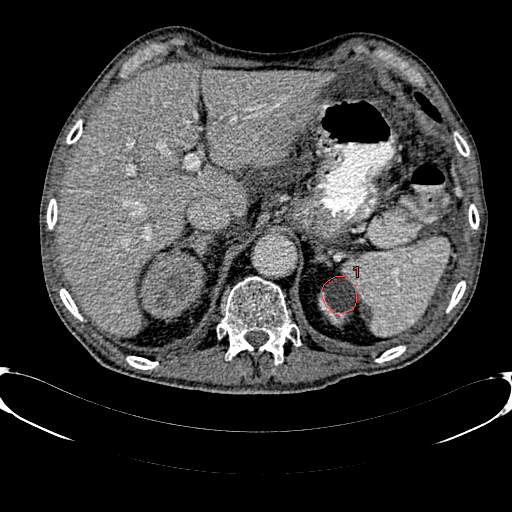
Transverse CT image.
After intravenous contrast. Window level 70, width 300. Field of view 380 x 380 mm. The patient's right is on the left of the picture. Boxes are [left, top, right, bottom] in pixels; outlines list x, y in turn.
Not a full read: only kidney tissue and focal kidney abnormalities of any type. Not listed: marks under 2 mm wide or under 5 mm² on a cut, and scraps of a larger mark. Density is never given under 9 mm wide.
Right kidney tissue: outline [174, 251, 181, 252, 184, 255, 193, 257, 195, 259, 195, 261, 200, 265, 201, 282, 196, 293, 191, 297, 183, 308, 173, 314, 161, 315, 160, 317, 156, 317, 144, 307, 143, 299, 140, 296, 141, 287, 143, 286, 143, 280, 146, 277, 147, 271, 151, 267, 151, 265, 160, 256, 167, 255, 168, 253]. Left kidney tissue: outline [322, 292, 327, 305, 334, 312, 336, 313, 343, 312, 354, 307, 353, 311, 341, 322, 339, 323, 332, 321, 324, 314, 318, 302, 318, 298], cut through its upper third.
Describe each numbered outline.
1. Focal lesion of the left kidney, 2.6 x 2.5 cm, attenuation near 5 HU, close to water in density, hypodense to the adjacent parenchyma (95 HU).